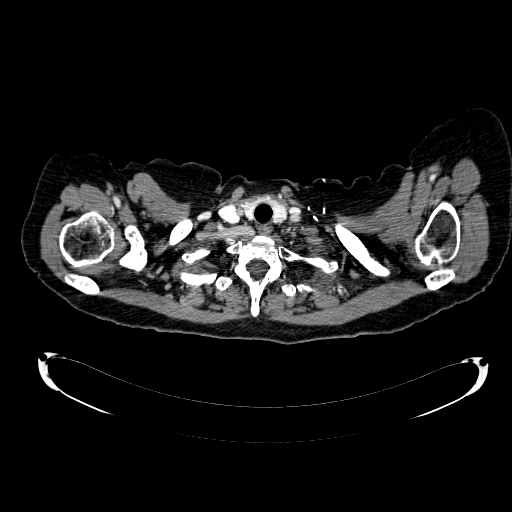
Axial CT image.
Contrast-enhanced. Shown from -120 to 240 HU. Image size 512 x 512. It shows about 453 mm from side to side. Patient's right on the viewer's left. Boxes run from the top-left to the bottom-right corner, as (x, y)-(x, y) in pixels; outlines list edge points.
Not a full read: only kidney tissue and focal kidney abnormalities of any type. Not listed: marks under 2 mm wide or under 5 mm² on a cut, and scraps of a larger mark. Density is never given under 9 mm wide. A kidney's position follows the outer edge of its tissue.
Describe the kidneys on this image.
This slice is roughly 27 cm above the level of the kidneys and shows no kidney.